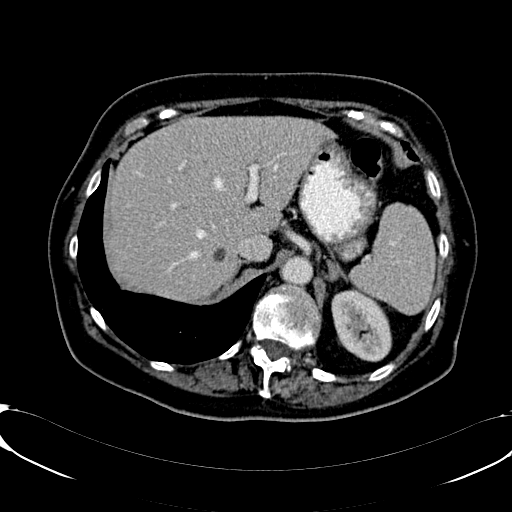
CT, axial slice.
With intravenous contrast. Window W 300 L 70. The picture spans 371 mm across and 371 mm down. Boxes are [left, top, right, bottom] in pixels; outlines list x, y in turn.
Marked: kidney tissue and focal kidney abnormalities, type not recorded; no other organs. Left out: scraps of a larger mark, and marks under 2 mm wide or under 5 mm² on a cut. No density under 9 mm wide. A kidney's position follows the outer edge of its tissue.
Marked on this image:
No right kidney on this image. Left kidney tissue: outline [343, 290, 356, 290, 365, 294, 380, 306, 384, 312, 391, 326, 392, 344, 390, 351, 383, 359, 378, 361, 367, 361, 363, 358, 360, 358, 356, 354, 348, 350, 340, 340, 332, 317, 332, 297]; the slice crosses its upper third.
No abnormality is recorded in the left kidney on this cut.